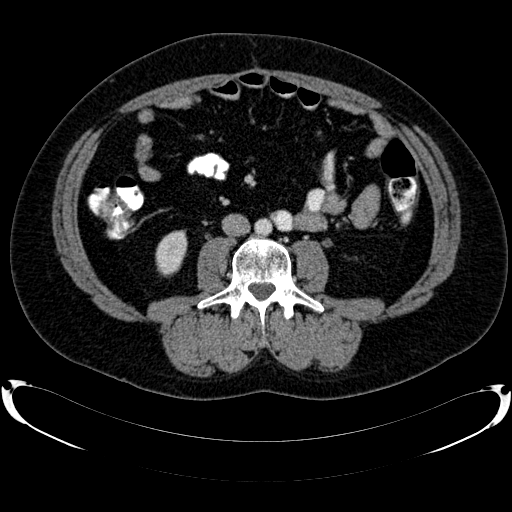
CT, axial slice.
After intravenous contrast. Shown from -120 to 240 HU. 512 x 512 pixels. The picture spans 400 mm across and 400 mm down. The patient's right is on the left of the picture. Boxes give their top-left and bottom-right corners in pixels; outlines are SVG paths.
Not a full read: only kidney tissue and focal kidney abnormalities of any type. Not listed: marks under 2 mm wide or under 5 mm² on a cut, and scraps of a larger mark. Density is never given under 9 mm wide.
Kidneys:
Right kidney x1=154 y1=230 x2=189 y2=277; the slice crosses its lower pole. No left kidney on this image.
No focal abnormality is marked in the right kidney on this image.